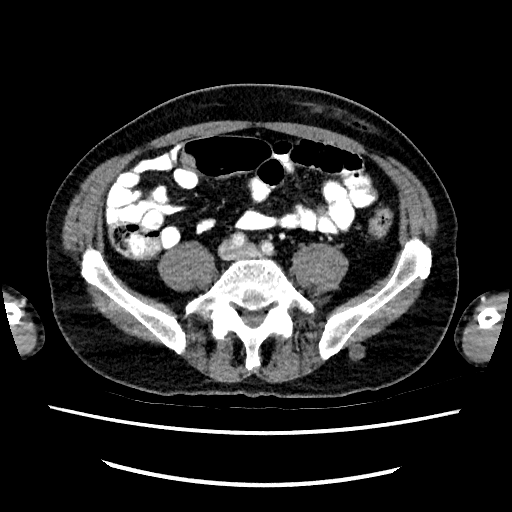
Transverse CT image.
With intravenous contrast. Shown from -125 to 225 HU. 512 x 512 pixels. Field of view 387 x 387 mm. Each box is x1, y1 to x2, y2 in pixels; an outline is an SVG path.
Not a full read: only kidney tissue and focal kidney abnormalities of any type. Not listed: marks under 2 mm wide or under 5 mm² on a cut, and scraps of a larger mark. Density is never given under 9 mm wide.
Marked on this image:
This slice is about 6 cm below the level of the kidney and shows no kidney.